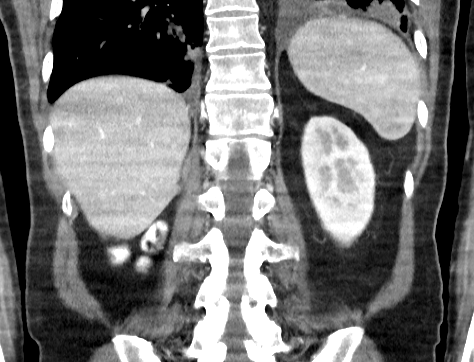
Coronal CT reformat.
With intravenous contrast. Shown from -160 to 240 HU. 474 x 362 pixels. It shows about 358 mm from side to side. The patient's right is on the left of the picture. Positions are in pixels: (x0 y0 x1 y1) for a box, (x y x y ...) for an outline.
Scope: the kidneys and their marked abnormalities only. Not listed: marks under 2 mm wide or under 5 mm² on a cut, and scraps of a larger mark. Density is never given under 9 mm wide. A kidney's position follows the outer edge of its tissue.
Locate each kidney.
The right kidney is not seen on this cut. Left kidney (300 114 377 247).
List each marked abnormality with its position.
No lesion is recorded in the left kidney on this cut.